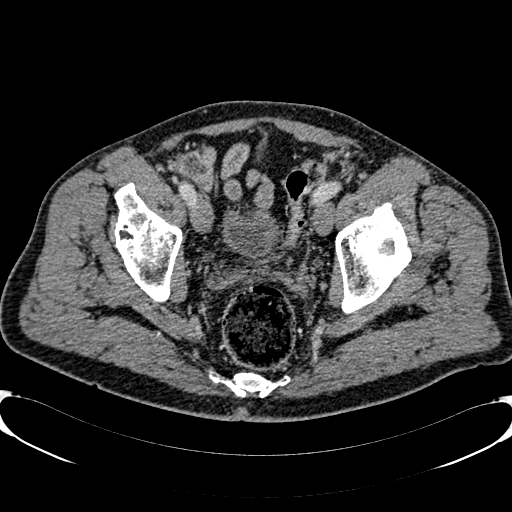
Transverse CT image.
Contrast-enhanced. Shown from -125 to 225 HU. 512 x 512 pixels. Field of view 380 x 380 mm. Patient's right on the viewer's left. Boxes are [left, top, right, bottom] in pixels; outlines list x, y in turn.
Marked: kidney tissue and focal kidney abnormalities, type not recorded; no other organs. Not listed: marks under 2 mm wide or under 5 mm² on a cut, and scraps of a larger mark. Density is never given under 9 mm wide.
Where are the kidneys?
This slice is roughly 13 cm below the level of the kidneys and shows no kidney.
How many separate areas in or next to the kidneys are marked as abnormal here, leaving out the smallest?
None.